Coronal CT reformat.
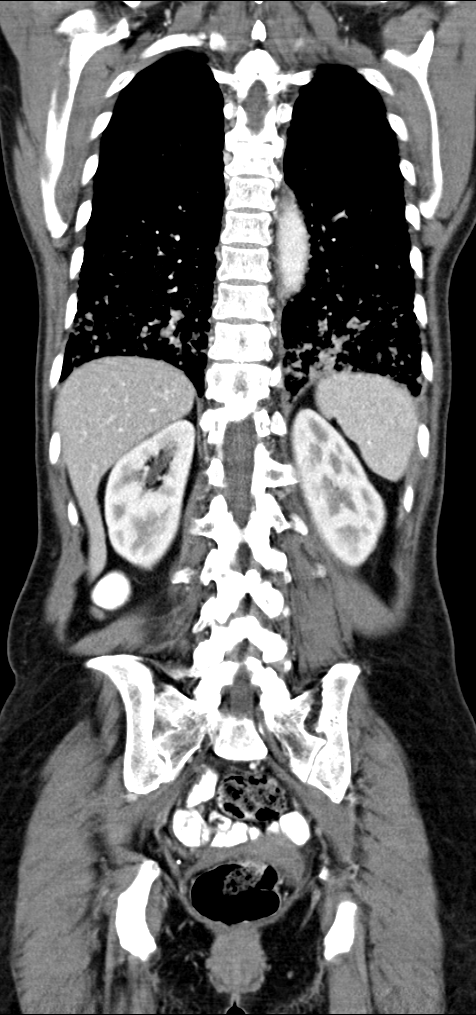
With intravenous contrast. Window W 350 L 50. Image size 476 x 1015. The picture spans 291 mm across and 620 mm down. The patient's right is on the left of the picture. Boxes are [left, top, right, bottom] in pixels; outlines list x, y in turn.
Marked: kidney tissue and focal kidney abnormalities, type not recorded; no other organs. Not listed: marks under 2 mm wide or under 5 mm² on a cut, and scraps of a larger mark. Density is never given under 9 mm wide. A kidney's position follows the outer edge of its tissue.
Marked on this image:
Right kidney [102, 418, 197, 569]. Left kidney tissue: [290, 407, 388, 570].
No focal abnormality is marked in the right kidney on this image.